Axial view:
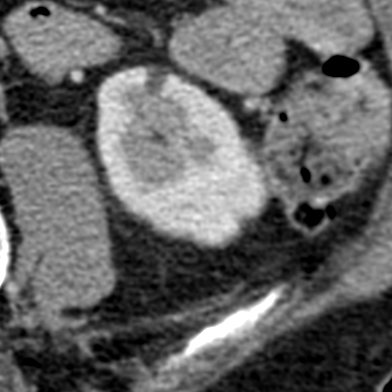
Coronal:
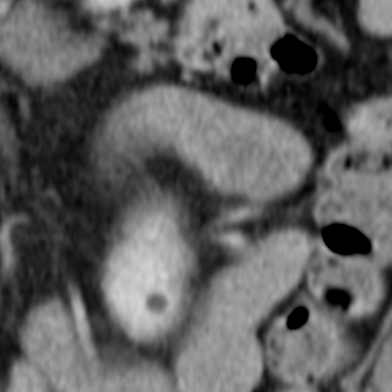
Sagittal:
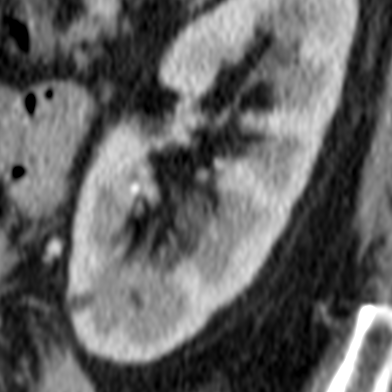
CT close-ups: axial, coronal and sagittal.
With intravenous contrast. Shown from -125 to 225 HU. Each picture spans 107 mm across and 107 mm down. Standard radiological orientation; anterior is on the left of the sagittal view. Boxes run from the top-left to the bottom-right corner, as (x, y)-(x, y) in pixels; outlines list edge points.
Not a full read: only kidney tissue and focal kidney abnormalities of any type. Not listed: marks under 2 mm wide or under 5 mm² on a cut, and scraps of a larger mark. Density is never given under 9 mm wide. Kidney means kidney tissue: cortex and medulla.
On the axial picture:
Left kidney tissue: (94, 62)-(277, 251), cut through its lower pole.
Lesion of the left kidney, anterior part, 9 x 7 mm, at (142, 61)-(173, 98).
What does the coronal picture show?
Left kidney (99, 193)-(196, 342).
- 6 x 6 mm lesion of the left kidney, lower pole, at (144, 293)-(170, 318).
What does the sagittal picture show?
The left renal parenchyma is at (65, 0)-(360, 370) (cut off by the picture's edge).
- 9 x 6 mm lesion of the left kidney, anterior lower pole, at (62, 292)-(97, 319).
The lesion at (142, 61)-(173, 98) (axial), (144, 293)-(170, 318) (coronal) and (62, 292)-(97, 319) (sagittal) is one and the same: left kidney, anterior lower pole, 7 x 9 x 6 mm (transverse x AP x craniocaudal).